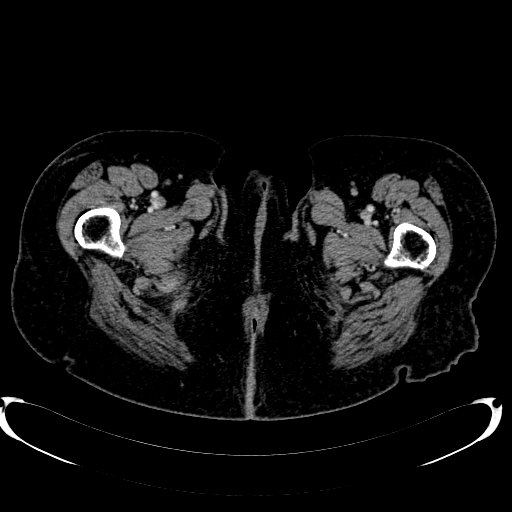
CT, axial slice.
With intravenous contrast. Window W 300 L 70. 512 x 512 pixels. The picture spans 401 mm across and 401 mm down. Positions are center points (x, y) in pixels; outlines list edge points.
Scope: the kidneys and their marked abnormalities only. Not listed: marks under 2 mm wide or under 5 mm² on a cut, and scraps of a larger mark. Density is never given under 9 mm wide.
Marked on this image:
The slice lies below the level of the kidneys, by about 21 cm; no kidney tissue is cut.